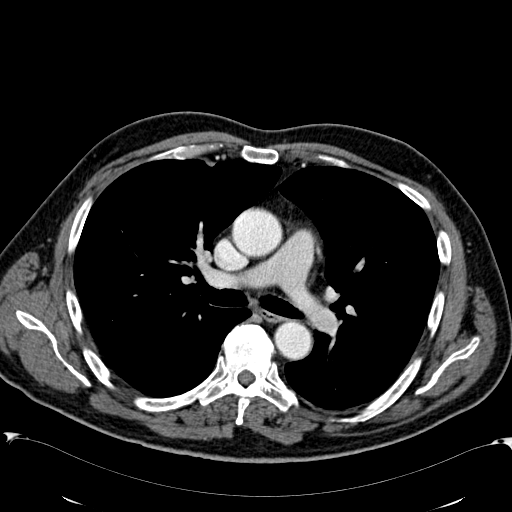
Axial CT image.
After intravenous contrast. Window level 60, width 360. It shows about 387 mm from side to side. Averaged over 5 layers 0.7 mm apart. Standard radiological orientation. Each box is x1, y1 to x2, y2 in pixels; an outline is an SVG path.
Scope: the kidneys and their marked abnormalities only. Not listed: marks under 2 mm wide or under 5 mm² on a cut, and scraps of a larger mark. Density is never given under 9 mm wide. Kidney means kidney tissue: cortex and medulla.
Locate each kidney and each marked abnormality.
The slice lies above the level of the kidneys, by about 14 cm; no kidney tissue is cut.